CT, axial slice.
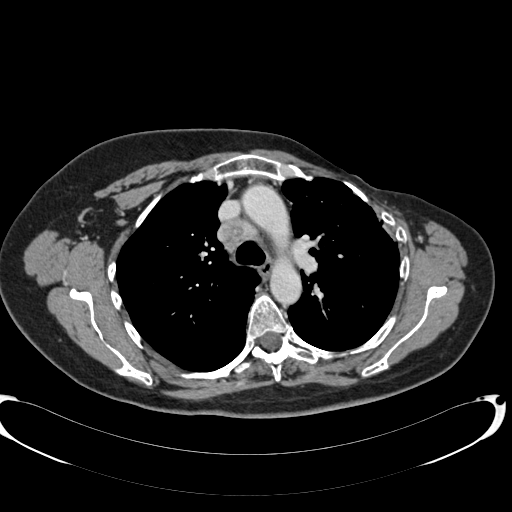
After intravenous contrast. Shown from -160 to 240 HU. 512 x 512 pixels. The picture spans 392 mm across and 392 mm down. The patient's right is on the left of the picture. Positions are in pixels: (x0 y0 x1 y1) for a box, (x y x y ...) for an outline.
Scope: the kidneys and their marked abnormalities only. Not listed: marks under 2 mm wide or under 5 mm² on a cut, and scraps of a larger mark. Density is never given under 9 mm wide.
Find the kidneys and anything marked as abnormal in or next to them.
No kidney is on this slice, which lies about 19 cm above the level of the kidneys.